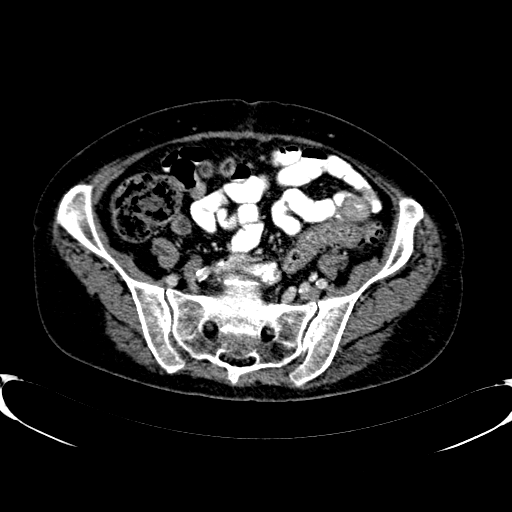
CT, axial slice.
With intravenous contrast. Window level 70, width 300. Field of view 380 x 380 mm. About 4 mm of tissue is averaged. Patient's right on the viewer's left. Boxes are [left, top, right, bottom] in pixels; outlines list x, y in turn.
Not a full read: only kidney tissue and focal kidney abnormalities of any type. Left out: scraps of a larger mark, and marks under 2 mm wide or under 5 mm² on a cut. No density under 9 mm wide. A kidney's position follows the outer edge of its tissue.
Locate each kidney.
No kidney is on this slice, which lies roughly 4 cm below the level of the kidney.
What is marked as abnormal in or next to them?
None.